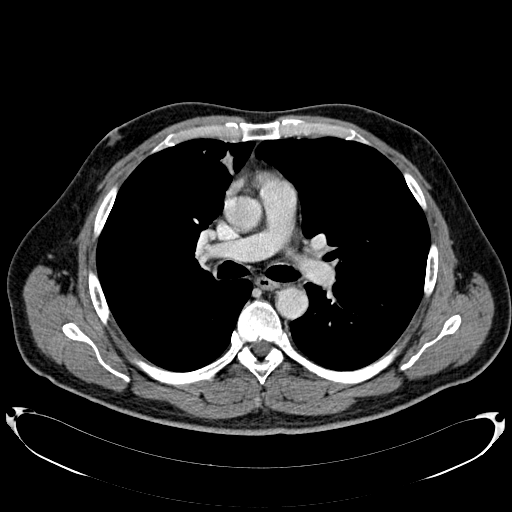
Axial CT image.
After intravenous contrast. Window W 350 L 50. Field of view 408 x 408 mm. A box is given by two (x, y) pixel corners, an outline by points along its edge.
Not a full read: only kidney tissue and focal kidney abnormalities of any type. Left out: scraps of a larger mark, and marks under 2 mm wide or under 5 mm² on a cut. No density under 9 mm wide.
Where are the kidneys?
This slice is roughly 18 cm above the level of the kidneys and shows no kidney.
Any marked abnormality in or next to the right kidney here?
No.
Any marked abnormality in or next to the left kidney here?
No.